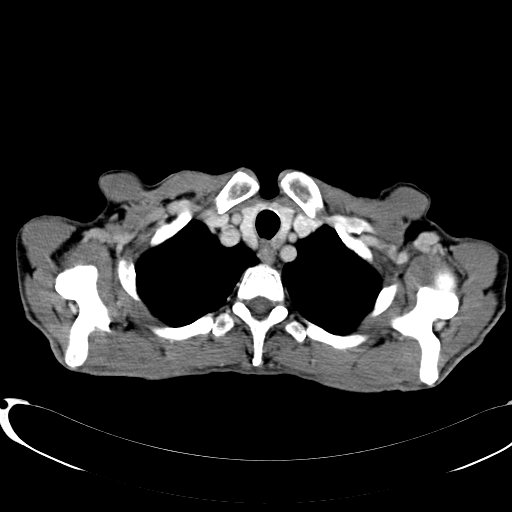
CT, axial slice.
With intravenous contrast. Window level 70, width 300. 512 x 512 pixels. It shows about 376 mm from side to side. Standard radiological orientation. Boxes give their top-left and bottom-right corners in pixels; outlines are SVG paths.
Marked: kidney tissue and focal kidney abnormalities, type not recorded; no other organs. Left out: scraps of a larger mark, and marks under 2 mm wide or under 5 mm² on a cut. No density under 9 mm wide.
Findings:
No kidney is on this slice, which lies roughly 24 cm above the level of the kidneys.